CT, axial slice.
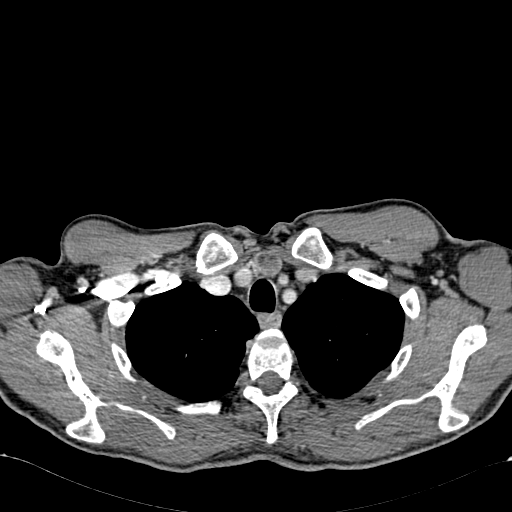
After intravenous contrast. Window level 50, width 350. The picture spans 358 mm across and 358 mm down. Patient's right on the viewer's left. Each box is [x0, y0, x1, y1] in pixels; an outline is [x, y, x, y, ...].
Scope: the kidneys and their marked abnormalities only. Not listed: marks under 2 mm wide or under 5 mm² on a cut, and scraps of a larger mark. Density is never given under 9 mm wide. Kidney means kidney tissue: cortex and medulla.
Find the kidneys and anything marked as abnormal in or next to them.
This slice is about 24 cm above the level of the kidney and shows no kidney.